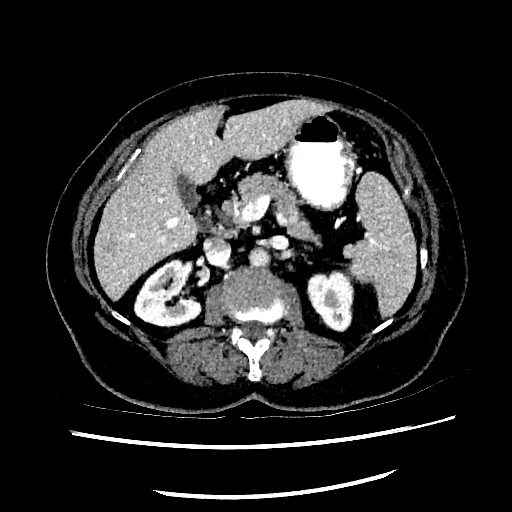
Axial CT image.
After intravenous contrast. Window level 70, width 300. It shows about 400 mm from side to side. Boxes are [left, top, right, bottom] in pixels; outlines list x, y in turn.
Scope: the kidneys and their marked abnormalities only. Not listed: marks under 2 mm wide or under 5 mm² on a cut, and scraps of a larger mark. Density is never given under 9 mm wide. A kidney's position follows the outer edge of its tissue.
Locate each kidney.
Right kidney [133, 257, 202, 328], cut through its middle third. Left kidney tissue: [307, 271, 355, 333], cut through its upper third.
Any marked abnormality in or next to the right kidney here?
No. No focal abnormality is marked in the right kidney on this image.
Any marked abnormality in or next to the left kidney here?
No. No focal abnormality is marked in the left kidney on this image.